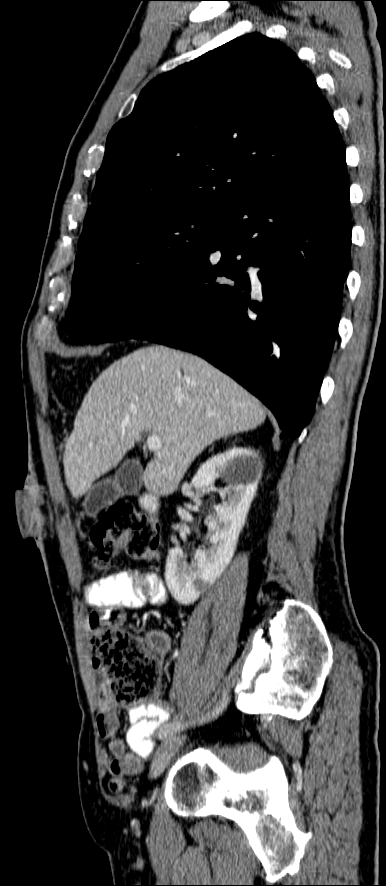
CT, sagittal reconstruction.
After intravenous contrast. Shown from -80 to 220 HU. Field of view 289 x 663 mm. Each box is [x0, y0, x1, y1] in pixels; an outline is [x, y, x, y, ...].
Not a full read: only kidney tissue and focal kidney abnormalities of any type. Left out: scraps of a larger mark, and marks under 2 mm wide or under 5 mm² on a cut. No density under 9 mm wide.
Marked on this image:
Right kidney tissue: in two parts, outline [260, 467, 260, 472, 263, 474, 257, 481, 258, 485, 256, 487, 256, 493, 253, 497, 251, 505, 248, 508, 248, 515, 245, 519, 239, 537, 237, 539, 235, 551, 227, 567, 224, 569, 224, 571, 221, 573, 221, 575, 210, 587, 208, 583, 202, 578, 197, 579, 194, 587, 197, 591, 200, 591, 201, 594, 193, 603, 188, 605, 177, 603, 171, 591, 168, 588, 165, 579, 165, 566, 169, 552, 172, 548, 176, 546, 176, 544, 179, 544, 187, 556, 188, 562, 190, 563, 192, 557, 195, 554, 196, 549, 202, 547, 209, 538, 209, 524, 215, 518, 216, 507, 222, 501, 221, 494, 224, 492, 221, 487, 224, 485, 229, 487, 230, 485, 237, 485, 239, 483, 246, 483, 248, 481, 251, 481, 254, 478] and outline [229, 447, 249, 447, 251, 449, 251, 456, 240, 457, 231, 463, 225, 469, 221, 476, 216, 480, 213, 487, 206, 491, 200, 499, 195, 499, 187, 495, 184, 491, 184, 487, 191, 482, 191, 479, 195, 474, 196, 470, 206, 461, 211, 459, 214, 455, 219, 455, 223, 453].
The right kidney has a focal abnormality of 12 x 10 mm, lower pole, at [192, 577, 210, 593]; average density 60 HU, darker than the nearby kidney tissue (about 140 HU).
Focal abnormality of the right kidney, posterior upper pole, 35 x 22 mm, outline [253, 449, 259, 451, 260, 456, 259, 470, 254, 480, 246, 484, 231, 486, 228, 488, 227, 483, 220, 478, 222, 471, 229, 463, 237, 457, 248, 457]; average density 30 HU, lower than the kidney tissue beside it (about 120 HU).